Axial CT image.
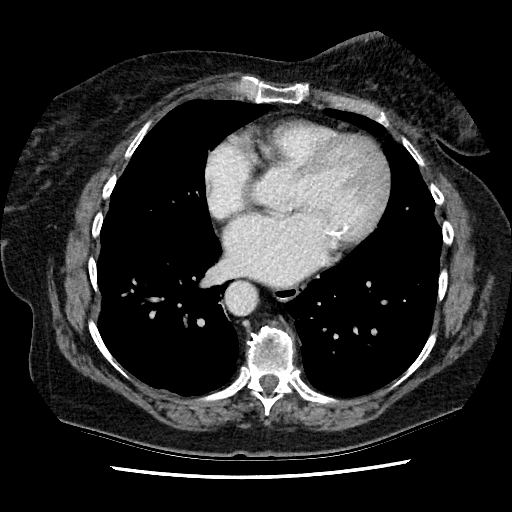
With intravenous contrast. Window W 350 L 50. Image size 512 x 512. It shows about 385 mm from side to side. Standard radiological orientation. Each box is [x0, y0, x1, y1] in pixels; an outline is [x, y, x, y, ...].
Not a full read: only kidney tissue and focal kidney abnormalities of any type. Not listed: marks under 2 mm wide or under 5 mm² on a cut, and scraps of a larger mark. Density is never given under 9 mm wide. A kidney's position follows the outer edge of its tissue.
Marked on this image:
The slice lies above the level of the kidneys, by about 4 cm; no kidney tissue is cut.